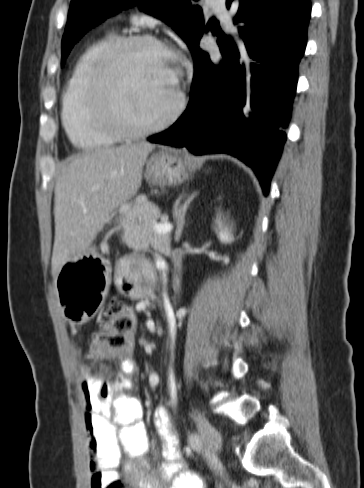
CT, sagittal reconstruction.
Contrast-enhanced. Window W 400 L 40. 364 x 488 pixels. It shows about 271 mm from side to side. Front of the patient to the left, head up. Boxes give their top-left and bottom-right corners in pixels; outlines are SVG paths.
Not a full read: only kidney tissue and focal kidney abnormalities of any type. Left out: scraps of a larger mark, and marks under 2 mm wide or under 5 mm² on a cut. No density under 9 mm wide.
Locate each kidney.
Left kidney tissue: outline M217 216H222L227 223L231 224L233 239L230 243L225 244L218 238L217 233L214 229V220Z.
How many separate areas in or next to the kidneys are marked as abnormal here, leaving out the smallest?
None.
No focal abnormality is marked in the left kidney on this image.